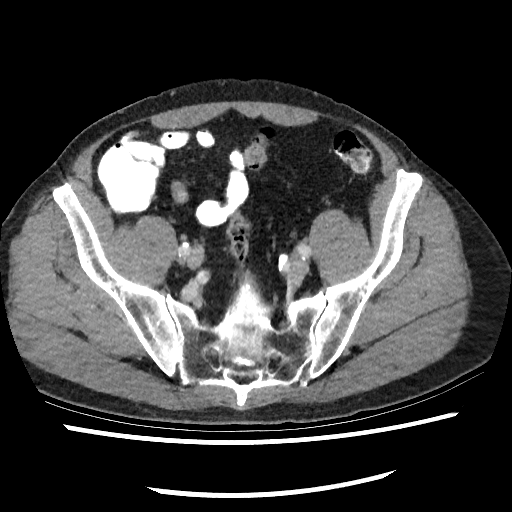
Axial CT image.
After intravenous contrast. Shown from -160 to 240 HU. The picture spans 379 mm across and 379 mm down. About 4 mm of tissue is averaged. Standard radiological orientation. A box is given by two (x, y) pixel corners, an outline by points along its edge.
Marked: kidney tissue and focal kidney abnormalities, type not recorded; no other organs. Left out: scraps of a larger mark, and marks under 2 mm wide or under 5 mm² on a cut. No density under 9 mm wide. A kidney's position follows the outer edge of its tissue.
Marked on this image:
No kidney is on this slice, which lies about 11 cm below the level of the kidneys.